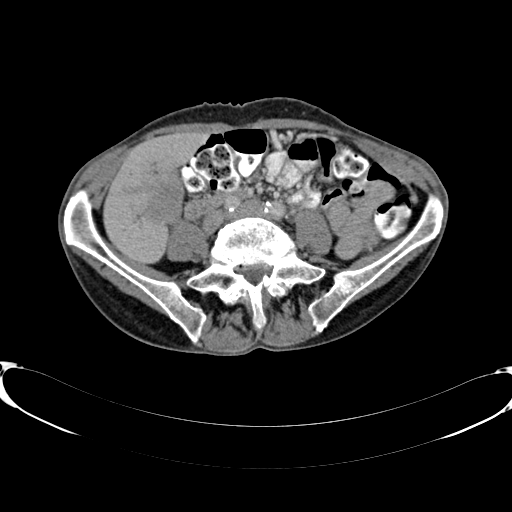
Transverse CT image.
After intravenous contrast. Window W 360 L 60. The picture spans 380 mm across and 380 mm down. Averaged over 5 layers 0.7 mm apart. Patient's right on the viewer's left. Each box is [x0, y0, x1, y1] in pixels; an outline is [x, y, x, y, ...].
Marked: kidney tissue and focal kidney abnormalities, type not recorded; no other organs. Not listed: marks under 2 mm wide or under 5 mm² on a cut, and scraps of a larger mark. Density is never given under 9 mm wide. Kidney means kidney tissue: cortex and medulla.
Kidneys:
The slice lies below the level of the kidneys, by roughly 3 cm; no kidney tissue is cut.